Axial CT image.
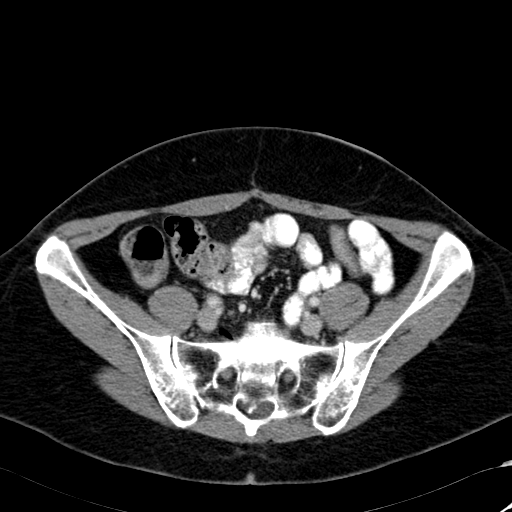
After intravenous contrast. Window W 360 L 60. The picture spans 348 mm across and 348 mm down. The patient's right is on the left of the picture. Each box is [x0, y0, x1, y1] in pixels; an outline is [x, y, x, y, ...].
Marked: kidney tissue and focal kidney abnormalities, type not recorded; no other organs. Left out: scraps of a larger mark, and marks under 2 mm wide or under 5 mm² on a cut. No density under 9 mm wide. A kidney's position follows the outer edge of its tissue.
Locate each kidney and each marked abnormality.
This slice is roughly 4 cm below the level of the kidneys and shows no kidney.